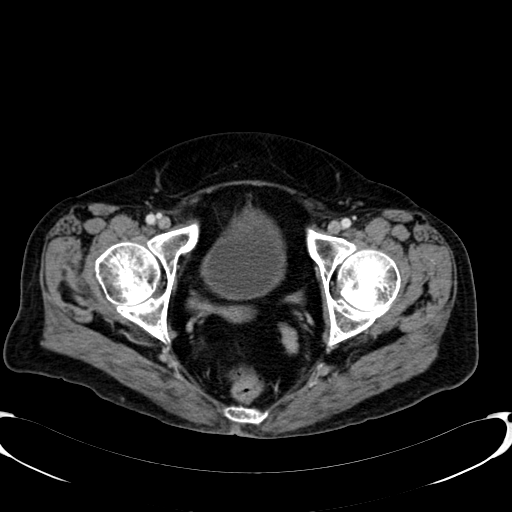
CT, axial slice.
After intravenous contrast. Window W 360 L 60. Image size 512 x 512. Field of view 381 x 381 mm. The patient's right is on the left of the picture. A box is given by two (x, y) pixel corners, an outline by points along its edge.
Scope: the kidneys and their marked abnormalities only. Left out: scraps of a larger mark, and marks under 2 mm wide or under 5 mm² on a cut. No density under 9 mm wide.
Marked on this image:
No kidney is on this slice, which lies roughly 13 cm below the level of the kidney.